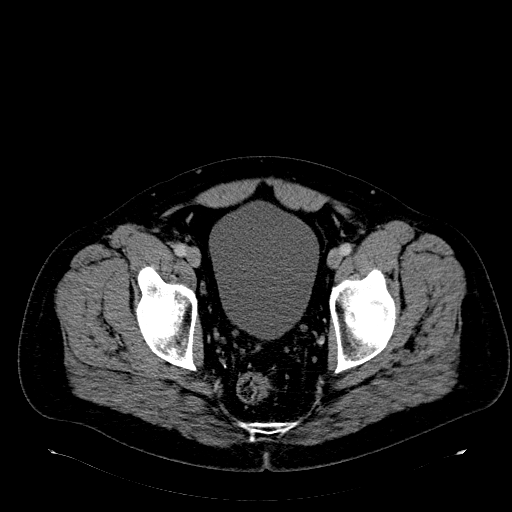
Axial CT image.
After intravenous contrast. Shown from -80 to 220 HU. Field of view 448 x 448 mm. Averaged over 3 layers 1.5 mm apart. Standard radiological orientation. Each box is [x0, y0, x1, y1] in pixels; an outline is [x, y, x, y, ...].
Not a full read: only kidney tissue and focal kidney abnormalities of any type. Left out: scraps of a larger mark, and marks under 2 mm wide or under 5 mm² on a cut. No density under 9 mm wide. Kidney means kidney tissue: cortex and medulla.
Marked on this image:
The slice lies below the level of the kidneys, by about 18 cm; no kidney tissue is cut.